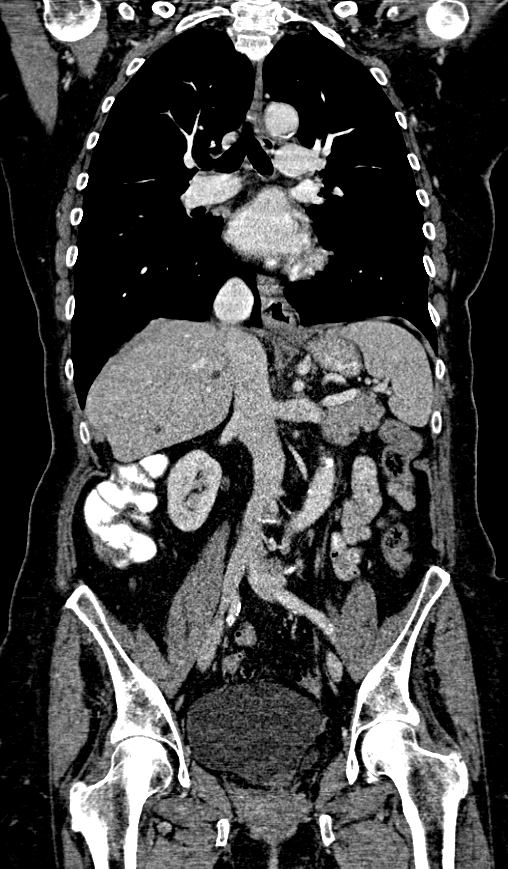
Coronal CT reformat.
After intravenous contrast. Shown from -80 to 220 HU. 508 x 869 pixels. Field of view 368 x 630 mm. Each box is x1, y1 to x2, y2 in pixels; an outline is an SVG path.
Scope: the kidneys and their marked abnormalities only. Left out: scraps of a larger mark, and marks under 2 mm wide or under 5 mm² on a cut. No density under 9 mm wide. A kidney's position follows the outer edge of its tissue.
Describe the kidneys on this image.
Right kidney tissue: x1=164 y1=448 x2=225 y2=534. The left kidney is not seen on this cut.
The right kidney shows no marked focal abnormality here.